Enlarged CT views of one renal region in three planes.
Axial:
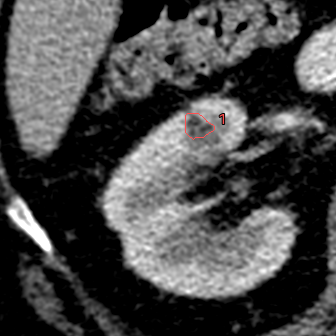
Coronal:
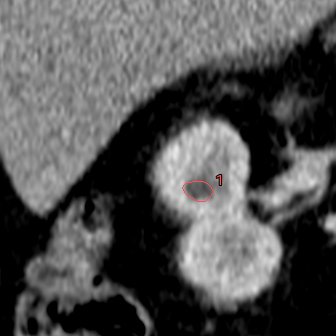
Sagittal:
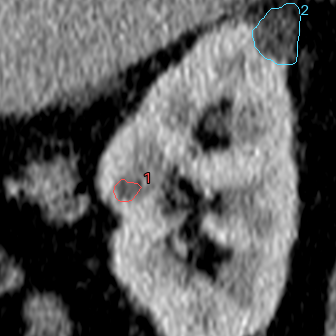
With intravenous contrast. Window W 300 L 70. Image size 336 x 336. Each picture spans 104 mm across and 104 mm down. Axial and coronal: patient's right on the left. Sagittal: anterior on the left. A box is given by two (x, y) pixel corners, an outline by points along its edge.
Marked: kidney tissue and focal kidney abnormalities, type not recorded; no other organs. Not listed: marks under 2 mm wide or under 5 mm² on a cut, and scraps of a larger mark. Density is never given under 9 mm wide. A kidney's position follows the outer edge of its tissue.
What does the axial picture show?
Right kidney tissue: outline (211, 98) (230, 101) (240, 107) (245, 115) (245, 133) (240, 143) (226, 154) (218, 155) (215, 160) (210, 162) (201, 163) (195, 169) (192, 180) (187, 183) (187, 187) (181, 198) (182, 201) (196, 205) (200, 209) (197, 216) (198, 220) (212, 226) (236, 226) (249, 218) (252, 213) (262, 208) (282, 208) (290, 214) (291, 220) (296, 223) (296, 238) (291, 241) (285, 263) (279, 269) (276, 269) (269, 279) (263, 280) (251, 288) (247, 288) (244, 293) (239, 293) (235, 296) (225, 296) (223, 298) (187, 298) (179, 293) (166, 293) (161, 285) (156, 285) (151, 280) (140, 277) (126, 263) (123, 239) (116, 232) (112, 231) (107, 220) (107, 213) (104, 209) (104, 196) (109, 188) (112, 174) (117, 172) (126, 155) (135, 149) (141, 143) (142, 139) (158, 128) (161, 128) (166, 120) (180, 114) (183, 109) (197, 101) (204, 101); the slice crosses its mid portion.
1. 9 x 7 mm abnormality of the right kidney, anterior part.
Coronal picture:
Right kidney tissue: outline (208, 120) (225, 123) (243, 143) (251, 162) (250, 174) (245, 180) (245, 206) (255, 218) (269, 225) (274, 230) (281, 246) (280, 265) (270, 285) (258, 296) (248, 299) (239, 306) (233, 307) (222, 306) (211, 301) (186, 281) (181, 267) (181, 248) (188, 226) (167, 207) (154, 183) (154, 171) (157, 162) (166, 149) (185, 132) (199, 123).
1. Abnormality of the right kidney, mid portion, 9 x 5 mm.
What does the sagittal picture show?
Right kidney tissue: outline (258, 17) (262, 19) (258, 28) (254, 31) (256, 46) (266, 57) (285, 66) (288, 94) (293, 100) (293, 135) (296, 145) (296, 168) (298, 171) (298, 221) (293, 246) (288, 251) (285, 264) (277, 314) (270, 319) (266, 330) (256, 335) (162, 335) (159, 328) (152, 319) (142, 308) (134, 303) (128, 292) (120, 285) (117, 279) (113, 264) (113, 244) (119, 227) (119, 220) (116, 213) (109, 208) (102, 197) (97, 184) (96, 172) (110, 144) (144, 104) (152, 89) (169, 69) (178, 65) (181, 59) (193, 49) (199, 40) (222, 26).
1. 8 x 6 mm abnormality of the right kidney, anterior mid portion.
2. The right kidney has an abnormality of 18 x 15 mm, posterior upper pole.
Axial (185, 113)-(215, 140), coronal (182, 181)-(214, 202) and sagittal (113, 179)-(142, 202) show the same abnormality: right kidney, anterior mid portion, 9 mm wide, 8 mm deep and 6 mm tall on these cuts.